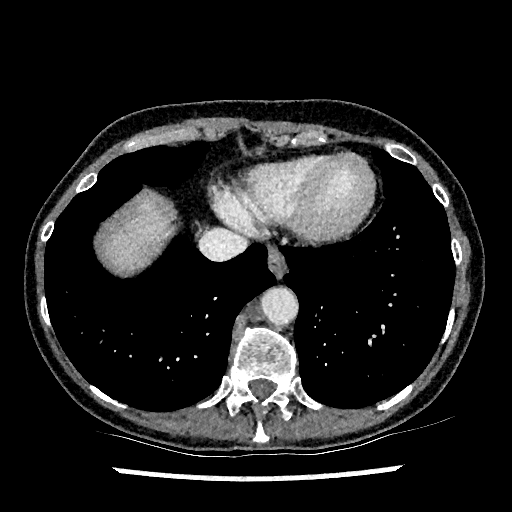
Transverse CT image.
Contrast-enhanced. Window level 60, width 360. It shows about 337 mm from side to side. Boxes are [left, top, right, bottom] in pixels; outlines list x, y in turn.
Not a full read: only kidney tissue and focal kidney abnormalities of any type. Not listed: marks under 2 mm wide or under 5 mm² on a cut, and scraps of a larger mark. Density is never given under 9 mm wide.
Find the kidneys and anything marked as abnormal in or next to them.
This slice is roughly 4 cm above the level of the kidneys and shows no kidney.